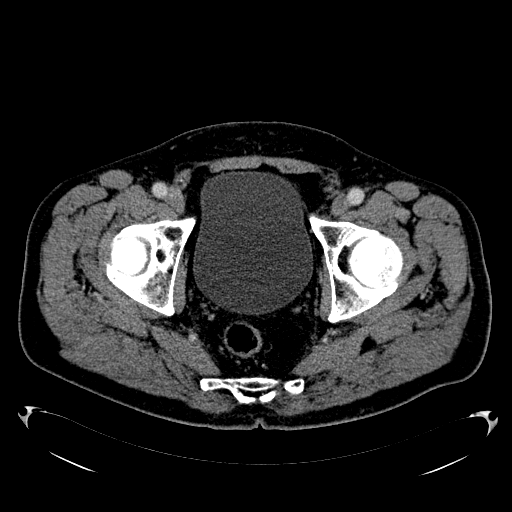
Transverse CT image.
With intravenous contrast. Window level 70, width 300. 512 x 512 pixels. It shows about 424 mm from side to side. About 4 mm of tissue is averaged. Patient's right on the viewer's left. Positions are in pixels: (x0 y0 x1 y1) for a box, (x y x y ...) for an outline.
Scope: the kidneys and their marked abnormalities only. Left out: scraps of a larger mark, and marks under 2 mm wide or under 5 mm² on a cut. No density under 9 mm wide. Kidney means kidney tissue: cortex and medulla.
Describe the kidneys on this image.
No kidney is on this slice, which lies about 16 cm below the level of the kidney.